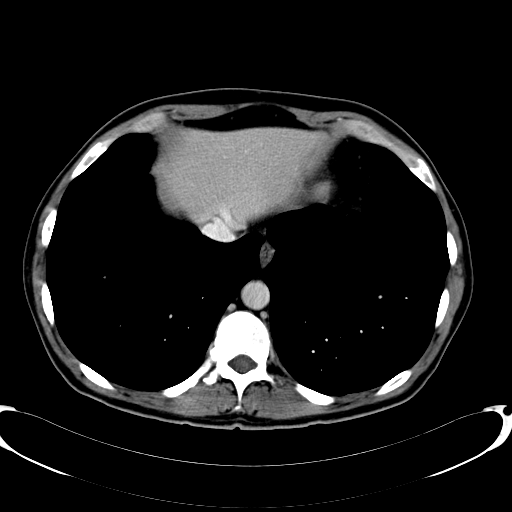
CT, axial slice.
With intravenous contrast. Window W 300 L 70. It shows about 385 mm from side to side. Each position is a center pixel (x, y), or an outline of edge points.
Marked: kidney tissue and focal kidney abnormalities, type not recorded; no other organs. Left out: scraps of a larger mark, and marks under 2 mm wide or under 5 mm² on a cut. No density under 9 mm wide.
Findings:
The slice lies above the level of the kidneys, by roughly 6 cm; no kidney tissue is cut.